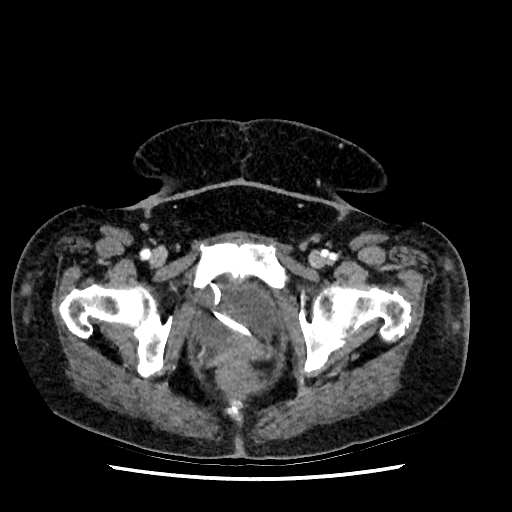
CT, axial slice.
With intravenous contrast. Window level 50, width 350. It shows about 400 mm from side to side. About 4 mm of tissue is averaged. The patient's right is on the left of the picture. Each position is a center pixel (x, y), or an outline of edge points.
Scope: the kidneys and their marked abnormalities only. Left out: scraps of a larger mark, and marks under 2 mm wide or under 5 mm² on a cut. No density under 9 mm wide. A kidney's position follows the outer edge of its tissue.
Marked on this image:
No kidney is on this slice, which lies roughly 15 cm below the level of the kidneys.